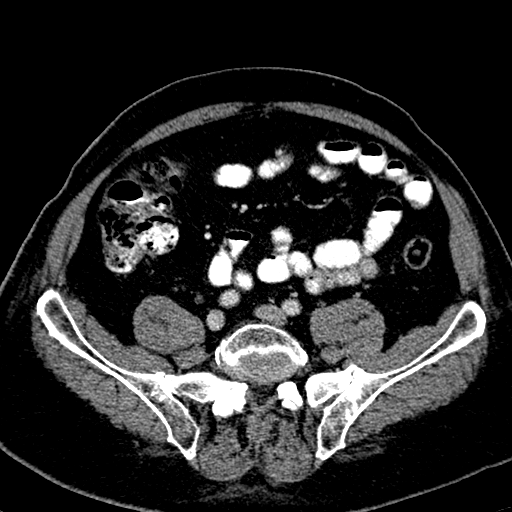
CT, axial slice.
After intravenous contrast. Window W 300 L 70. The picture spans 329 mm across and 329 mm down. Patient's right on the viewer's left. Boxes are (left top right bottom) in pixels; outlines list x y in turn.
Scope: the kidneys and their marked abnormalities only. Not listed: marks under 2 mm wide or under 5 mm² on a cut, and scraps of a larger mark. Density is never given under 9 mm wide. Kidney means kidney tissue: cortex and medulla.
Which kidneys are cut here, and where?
The slice lies below the level of the kidneys, by roughly 5 cm; no kidney tissue is cut.
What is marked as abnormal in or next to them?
None.